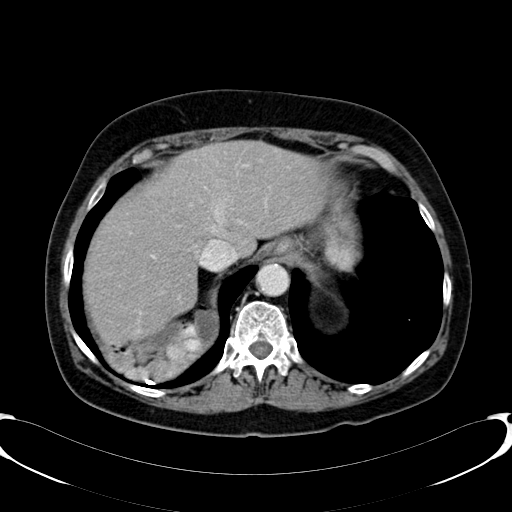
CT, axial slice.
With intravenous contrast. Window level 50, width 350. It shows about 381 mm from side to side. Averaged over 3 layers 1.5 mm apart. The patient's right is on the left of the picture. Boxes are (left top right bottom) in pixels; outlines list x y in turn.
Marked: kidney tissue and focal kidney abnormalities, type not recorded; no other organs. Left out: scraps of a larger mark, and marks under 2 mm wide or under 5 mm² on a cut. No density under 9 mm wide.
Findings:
No kidney is on this slice, which lies less than 3 cm above the level of the kidney.